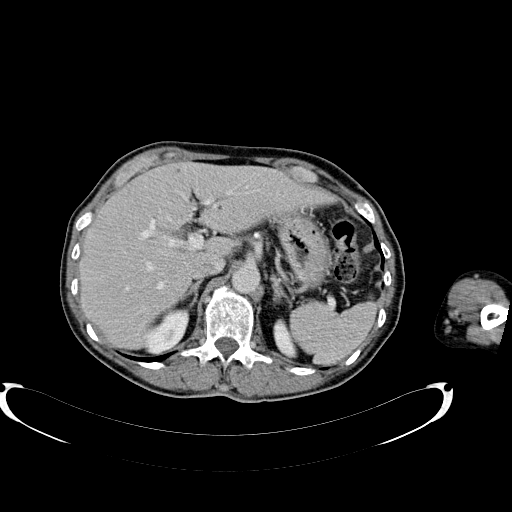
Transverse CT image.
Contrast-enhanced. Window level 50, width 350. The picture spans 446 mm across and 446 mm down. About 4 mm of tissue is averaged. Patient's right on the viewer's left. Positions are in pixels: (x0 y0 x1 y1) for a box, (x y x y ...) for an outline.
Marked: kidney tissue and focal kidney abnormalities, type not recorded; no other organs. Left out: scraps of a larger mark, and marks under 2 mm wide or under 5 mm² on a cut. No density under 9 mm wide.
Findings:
Right kidney (145 308 191 356); the slice crosses its upper pole. Left kidney (271 317 299 359); the slice crosses its upper pole.
No abnormality is recorded in either kidney on this cut.